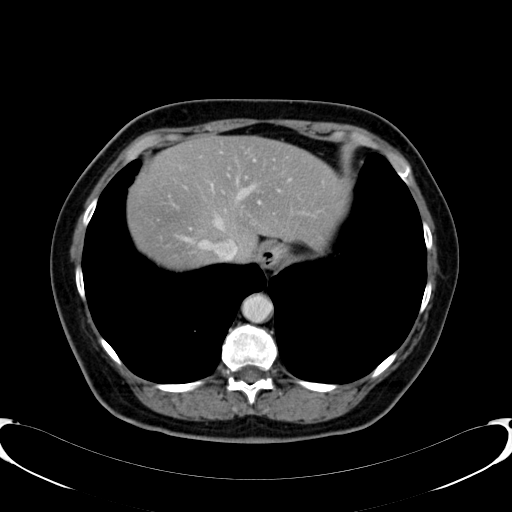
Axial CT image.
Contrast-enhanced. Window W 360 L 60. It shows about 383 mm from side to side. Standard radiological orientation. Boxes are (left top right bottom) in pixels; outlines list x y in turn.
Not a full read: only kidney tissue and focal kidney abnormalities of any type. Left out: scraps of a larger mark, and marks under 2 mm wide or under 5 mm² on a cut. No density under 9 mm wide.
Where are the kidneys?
No kidney is on this slice, which lies roughly 4 cm above the level of the kidneys.
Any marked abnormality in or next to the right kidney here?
No.
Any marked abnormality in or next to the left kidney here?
No.